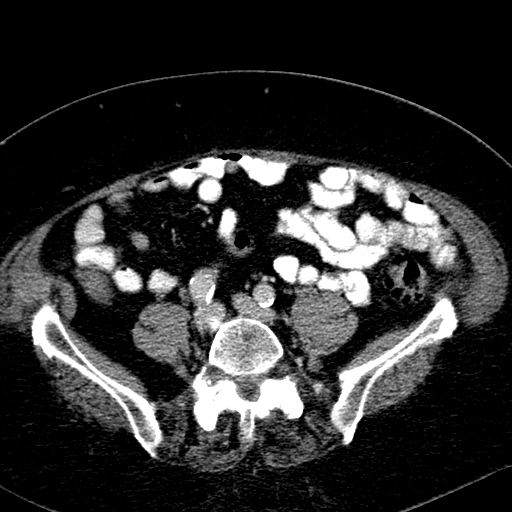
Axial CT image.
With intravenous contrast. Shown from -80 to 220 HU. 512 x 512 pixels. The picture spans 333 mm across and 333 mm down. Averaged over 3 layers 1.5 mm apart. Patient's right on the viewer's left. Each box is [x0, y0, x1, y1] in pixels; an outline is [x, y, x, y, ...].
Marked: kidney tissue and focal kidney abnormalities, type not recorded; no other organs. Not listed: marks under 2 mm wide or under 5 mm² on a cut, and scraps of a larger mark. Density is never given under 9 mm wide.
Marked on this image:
This slice is about 4 cm below the level of the kidneys and shows no kidney.